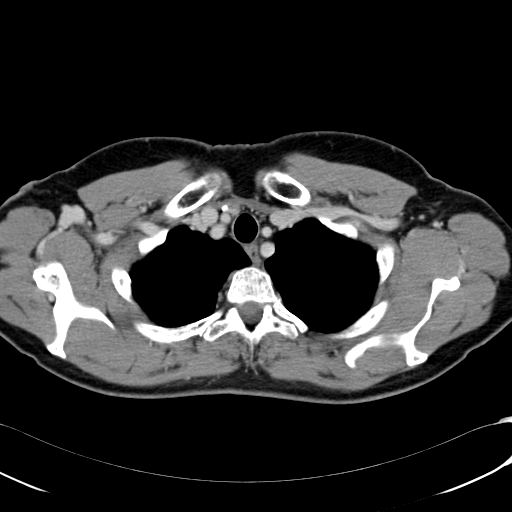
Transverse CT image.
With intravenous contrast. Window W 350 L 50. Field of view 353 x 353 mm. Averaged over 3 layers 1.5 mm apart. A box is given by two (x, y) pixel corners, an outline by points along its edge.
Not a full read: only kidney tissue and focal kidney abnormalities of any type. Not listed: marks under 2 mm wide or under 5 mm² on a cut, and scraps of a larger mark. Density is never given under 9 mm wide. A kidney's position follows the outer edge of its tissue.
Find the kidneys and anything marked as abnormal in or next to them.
This slice is about 24 cm above the level of the kidneys and shows no kidney.